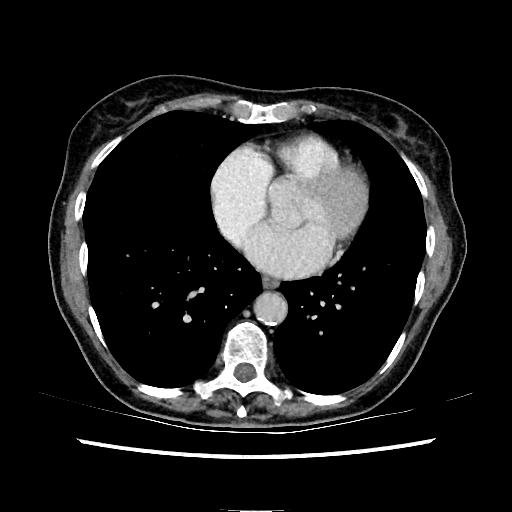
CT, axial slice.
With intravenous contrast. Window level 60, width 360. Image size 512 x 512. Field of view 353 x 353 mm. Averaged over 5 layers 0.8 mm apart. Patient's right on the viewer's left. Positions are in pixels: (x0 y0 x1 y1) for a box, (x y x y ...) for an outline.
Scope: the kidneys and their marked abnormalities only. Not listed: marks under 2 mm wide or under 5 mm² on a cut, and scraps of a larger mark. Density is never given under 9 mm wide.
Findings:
The slice lies above the level of the kidneys, by about 9 cm; no kidney tissue is cut.